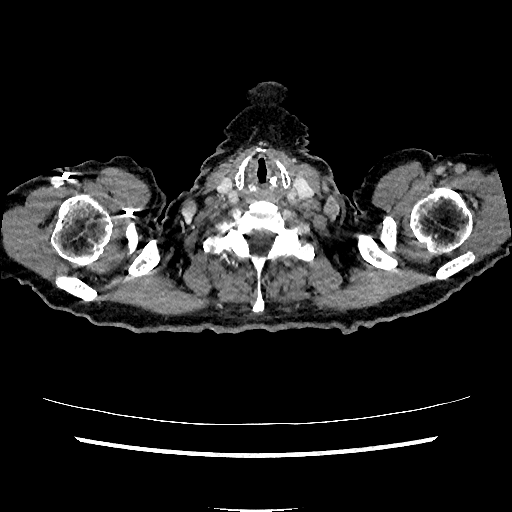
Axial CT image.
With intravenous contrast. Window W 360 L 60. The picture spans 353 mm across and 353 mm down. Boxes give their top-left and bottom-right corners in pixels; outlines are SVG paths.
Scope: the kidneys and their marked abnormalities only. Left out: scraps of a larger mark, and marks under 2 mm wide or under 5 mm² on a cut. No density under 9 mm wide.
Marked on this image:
No kidney is on this slice, which lies about 26 cm above the level of the kidneys.